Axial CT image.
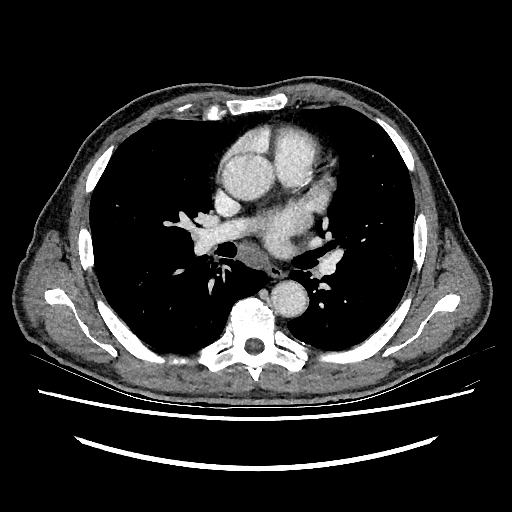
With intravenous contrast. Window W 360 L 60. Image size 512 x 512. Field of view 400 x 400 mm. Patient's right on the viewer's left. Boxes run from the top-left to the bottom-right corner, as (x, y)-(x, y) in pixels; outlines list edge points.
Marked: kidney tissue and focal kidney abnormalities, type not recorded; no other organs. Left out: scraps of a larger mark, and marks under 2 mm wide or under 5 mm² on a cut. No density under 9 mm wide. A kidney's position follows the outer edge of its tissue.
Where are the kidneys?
No kidney is on this slice, which lies roughly 12 cm above the level of the kidneys.
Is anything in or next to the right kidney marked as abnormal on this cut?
No.
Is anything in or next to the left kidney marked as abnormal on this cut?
No.